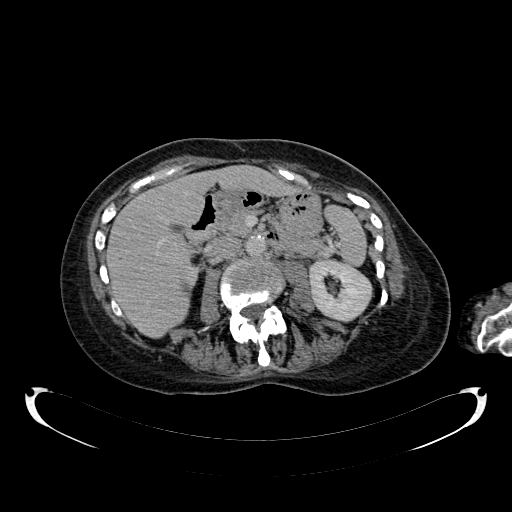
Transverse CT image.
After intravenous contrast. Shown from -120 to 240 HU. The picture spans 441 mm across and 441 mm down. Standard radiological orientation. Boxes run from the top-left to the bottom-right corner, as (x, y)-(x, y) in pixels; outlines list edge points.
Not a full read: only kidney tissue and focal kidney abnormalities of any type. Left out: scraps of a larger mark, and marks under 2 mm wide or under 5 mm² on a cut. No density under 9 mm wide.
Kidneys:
The right renal parenchyma is at (182, 264)-(201, 292). Left kidney tissue: (307, 257)-(374, 324).
The right kidney shows no marked focal lesion here.